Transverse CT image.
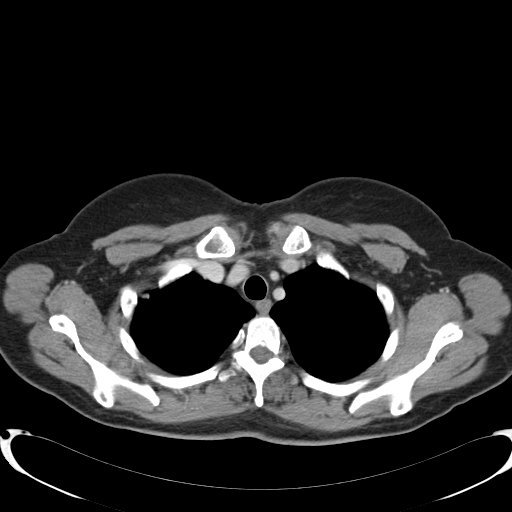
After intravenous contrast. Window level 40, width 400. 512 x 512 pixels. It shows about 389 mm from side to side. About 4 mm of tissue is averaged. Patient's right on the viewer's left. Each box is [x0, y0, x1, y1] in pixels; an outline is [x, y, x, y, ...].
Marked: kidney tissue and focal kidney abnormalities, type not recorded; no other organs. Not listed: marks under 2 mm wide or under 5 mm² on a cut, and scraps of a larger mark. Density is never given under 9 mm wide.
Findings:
The slice lies above the level of the kidneys, by about 21 cm; no kidney tissue is cut.